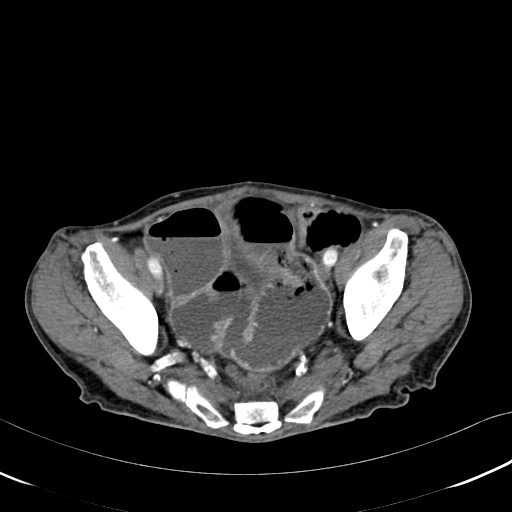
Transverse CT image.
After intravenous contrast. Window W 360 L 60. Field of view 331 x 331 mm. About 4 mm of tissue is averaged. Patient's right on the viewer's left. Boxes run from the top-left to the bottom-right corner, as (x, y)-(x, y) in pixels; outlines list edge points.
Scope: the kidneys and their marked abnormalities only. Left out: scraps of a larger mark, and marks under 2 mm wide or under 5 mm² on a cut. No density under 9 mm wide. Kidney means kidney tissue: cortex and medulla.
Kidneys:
This slice is roughly 15 cm below the level of the kidneys and shows no kidney.